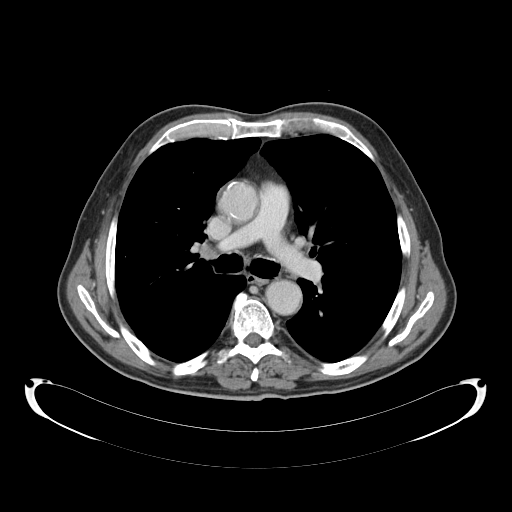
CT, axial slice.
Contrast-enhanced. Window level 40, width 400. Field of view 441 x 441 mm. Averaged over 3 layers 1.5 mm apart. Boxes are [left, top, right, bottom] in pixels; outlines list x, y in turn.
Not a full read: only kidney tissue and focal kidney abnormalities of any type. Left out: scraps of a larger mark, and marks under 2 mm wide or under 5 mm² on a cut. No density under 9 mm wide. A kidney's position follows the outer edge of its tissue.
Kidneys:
No kidney is on this slice, which lies roughly 15 cm above the level of the kidneys.